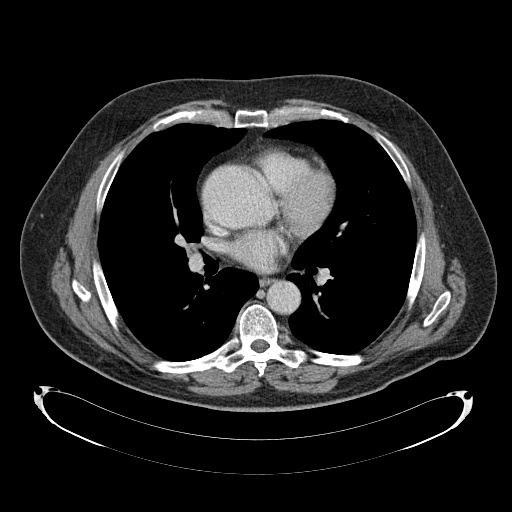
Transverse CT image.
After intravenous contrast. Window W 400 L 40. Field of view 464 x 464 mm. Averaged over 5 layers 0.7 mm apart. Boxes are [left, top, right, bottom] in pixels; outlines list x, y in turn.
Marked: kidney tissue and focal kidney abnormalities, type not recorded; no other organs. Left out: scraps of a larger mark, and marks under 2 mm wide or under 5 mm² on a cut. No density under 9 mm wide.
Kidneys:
The slice lies above the level of the kidneys, by roughly 14 cm; no kidney tissue is cut.